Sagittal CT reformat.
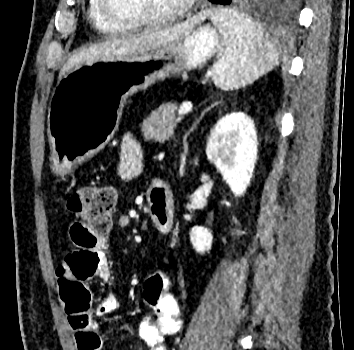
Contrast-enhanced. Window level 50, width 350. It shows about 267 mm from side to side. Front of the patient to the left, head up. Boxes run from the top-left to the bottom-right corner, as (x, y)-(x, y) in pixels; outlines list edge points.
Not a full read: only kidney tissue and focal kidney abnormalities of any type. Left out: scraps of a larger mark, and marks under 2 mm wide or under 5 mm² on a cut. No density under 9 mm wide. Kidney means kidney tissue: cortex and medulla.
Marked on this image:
Left kidney tissue: in two parts, outline (193, 227) (206, 227) (208, 229) (210, 229) (213, 233) (213, 243) (211, 245) (211, 249) (204, 255) (198, 254) (190, 244) (189, 232) (190, 229) and outline (233, 112) (243, 112) (254, 121) (257, 137) (257, 155) (254, 175) (244, 194) (239, 197) (232, 195) (216, 167) (211, 161) (209, 161) (206, 153) (207, 139) (210, 136) (213, 129) (218, 125) (219, 121) (226, 118).
No focal abnormality is marked in the left kidney on this image.